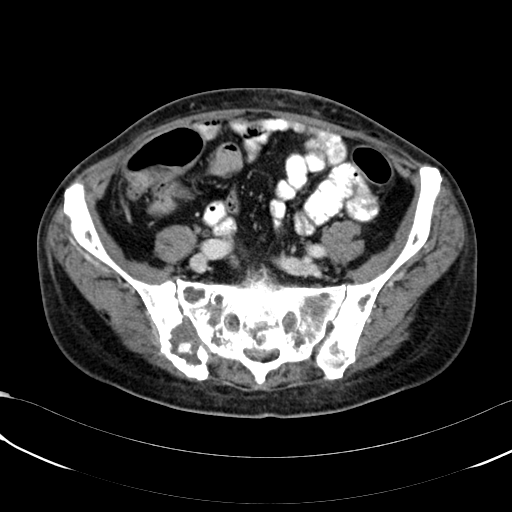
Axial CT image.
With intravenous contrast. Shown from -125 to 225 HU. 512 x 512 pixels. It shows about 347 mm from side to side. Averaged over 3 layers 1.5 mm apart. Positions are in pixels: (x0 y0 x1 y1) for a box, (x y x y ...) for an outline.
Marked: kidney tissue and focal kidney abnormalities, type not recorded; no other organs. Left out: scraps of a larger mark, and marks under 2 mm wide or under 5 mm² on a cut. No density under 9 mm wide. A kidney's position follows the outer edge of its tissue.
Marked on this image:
This slice is about 6 cm below the level of the kidneys and shows no kidney.